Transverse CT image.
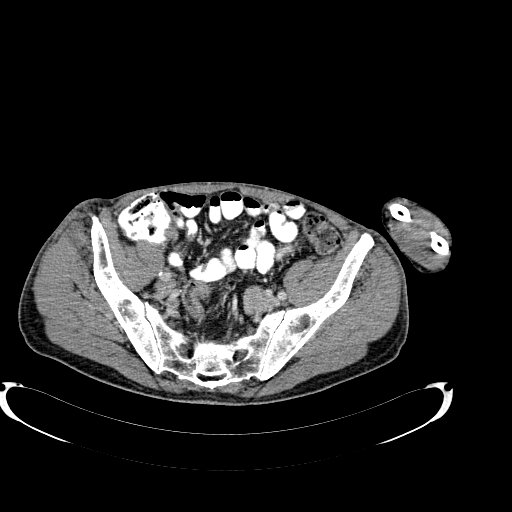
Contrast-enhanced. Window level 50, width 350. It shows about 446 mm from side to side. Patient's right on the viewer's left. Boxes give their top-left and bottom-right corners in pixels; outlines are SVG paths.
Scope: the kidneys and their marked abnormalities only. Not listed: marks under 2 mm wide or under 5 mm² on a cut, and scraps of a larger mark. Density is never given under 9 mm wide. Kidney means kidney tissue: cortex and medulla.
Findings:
This slice is about 9 cm below the level of the kidneys and shows no kidney.